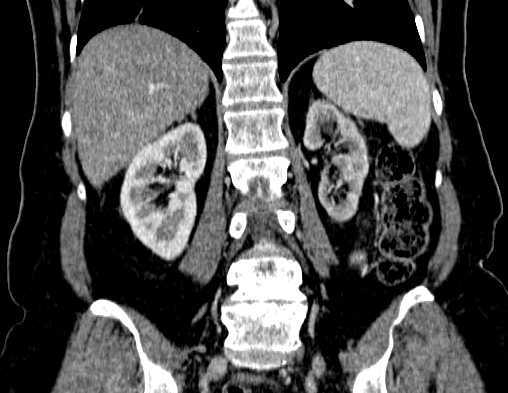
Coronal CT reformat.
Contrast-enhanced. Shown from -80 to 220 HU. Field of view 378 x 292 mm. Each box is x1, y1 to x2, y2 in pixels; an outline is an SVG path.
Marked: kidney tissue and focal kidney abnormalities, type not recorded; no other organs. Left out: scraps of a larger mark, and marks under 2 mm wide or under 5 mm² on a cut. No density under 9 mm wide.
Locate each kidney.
Right kidney x1=118 y1=121 x2=209 y2=262. Left kidney tissue: x1=301 y1=97 x2=372 y2=224.
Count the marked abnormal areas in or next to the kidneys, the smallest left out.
None.
No focal abnormality is marked in either kidney on this image.